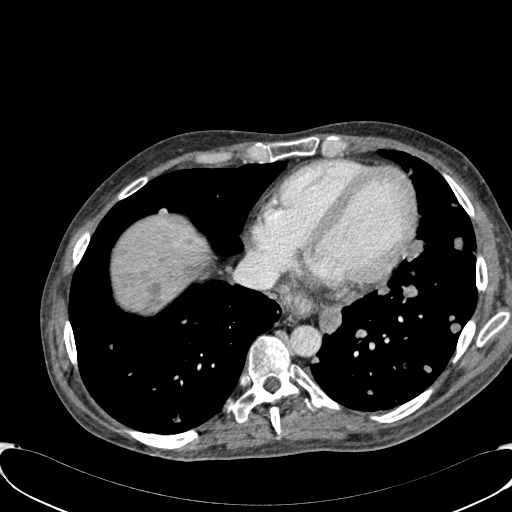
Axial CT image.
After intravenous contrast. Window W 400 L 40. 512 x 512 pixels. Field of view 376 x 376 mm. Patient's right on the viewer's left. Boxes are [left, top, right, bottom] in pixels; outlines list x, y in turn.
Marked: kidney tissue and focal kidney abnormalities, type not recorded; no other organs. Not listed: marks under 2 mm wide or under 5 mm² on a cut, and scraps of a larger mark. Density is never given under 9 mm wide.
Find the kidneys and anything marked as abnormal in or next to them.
No kidney is on this slice, which lies about 9 cm above the level of the kidneys.